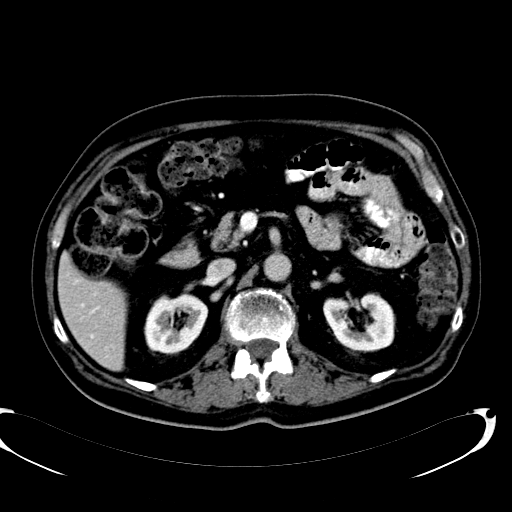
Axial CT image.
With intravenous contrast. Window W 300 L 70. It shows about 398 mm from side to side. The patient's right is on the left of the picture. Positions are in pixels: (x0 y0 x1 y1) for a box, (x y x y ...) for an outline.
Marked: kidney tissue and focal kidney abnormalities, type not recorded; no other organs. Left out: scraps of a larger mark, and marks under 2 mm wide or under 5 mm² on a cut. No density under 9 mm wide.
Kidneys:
The right renal parenchyma is at (143 294 210 356); the slice crosses its upper pole. The left renal parenchyma is at (322 292 396 352).
No lesion is recorded in either kidney on this cut.